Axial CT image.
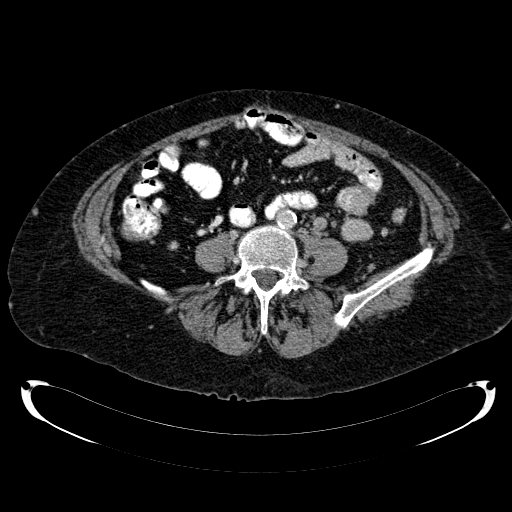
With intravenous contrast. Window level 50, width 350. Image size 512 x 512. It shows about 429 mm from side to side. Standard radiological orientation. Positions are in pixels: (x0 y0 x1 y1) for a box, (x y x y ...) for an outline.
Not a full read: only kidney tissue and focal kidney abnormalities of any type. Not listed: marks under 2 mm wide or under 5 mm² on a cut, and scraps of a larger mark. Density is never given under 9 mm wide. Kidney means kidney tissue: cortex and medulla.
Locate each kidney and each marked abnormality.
This slice is about 3 cm below the level of the kidney and shows no kidney.